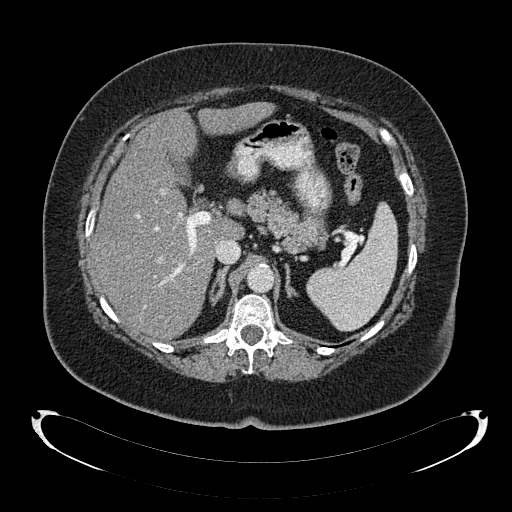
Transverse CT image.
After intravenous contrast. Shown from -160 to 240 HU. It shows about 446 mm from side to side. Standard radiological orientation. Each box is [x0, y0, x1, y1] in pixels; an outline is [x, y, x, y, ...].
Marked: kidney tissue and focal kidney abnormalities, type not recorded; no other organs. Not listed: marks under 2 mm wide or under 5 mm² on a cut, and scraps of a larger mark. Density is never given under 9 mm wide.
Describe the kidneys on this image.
No kidney is on this slice, which lies less than 3 cm above the level of the kidneys.